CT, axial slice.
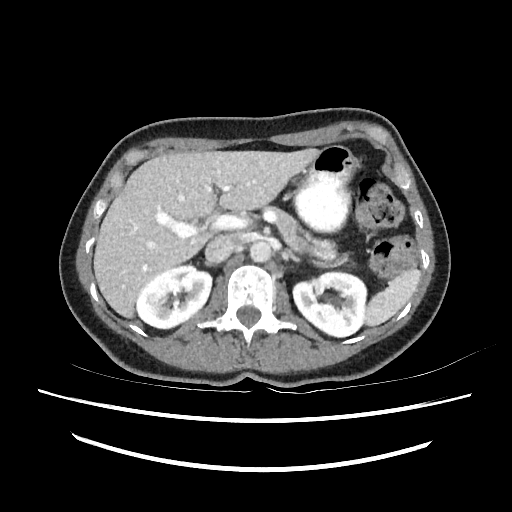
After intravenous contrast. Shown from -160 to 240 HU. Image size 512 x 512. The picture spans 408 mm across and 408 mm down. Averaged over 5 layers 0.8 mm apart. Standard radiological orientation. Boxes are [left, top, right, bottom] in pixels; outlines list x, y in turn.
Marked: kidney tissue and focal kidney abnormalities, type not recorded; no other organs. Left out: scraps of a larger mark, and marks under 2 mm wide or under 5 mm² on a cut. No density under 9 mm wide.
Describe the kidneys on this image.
Right kidney tissue: [135, 264, 214, 331]. Left kidney [291, 270, 369, 340].
No lesion is recorded in either kidney on this cut.